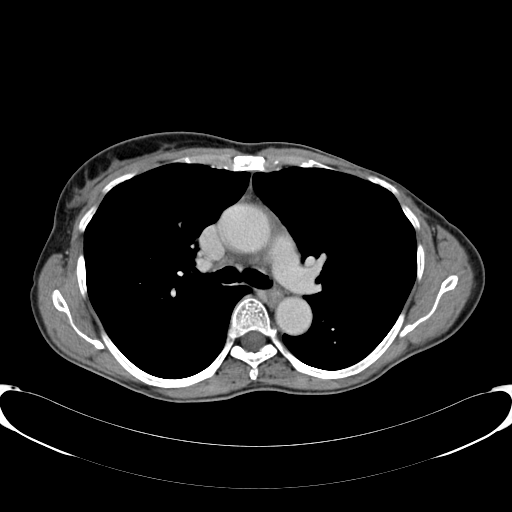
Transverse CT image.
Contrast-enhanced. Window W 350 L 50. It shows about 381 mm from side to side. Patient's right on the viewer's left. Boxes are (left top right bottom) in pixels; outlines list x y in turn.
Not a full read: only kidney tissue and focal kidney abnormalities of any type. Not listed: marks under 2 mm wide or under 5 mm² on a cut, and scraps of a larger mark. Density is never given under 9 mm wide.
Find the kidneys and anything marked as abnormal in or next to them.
This slice is roughly 15 cm above the level of the kidneys and shows no kidney.